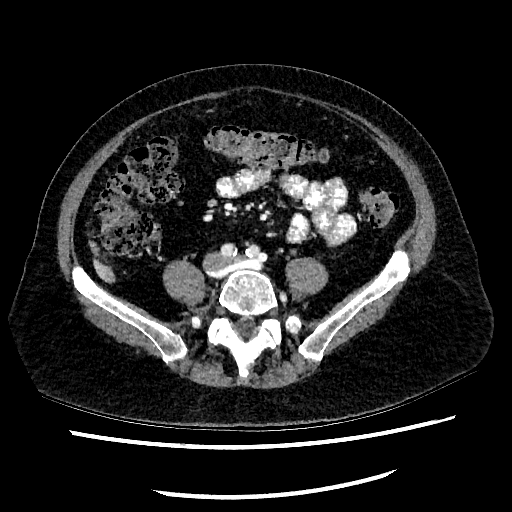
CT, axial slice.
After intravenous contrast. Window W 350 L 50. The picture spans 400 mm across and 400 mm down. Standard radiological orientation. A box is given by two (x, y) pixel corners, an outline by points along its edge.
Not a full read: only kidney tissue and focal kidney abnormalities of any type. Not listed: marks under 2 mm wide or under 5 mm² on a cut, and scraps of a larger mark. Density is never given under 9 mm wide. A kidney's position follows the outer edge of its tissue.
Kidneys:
No kidney is on this slice, which lies less than 3 cm below the level of the kidneys.